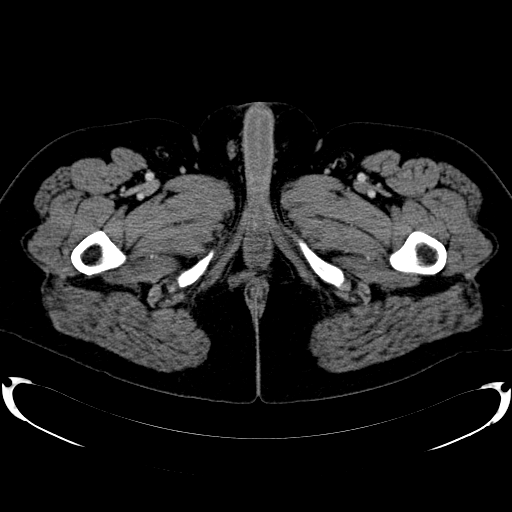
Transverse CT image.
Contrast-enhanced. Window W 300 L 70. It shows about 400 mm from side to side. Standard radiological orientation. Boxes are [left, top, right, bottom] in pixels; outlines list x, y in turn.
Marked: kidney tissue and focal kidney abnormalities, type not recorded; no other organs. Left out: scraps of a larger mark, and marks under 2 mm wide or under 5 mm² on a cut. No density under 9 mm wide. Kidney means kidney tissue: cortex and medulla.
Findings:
No kidney is on this slice, which lies about 26 cm below the level of the kidneys.